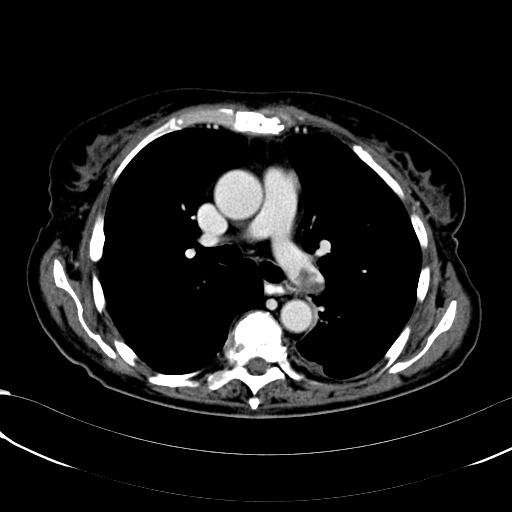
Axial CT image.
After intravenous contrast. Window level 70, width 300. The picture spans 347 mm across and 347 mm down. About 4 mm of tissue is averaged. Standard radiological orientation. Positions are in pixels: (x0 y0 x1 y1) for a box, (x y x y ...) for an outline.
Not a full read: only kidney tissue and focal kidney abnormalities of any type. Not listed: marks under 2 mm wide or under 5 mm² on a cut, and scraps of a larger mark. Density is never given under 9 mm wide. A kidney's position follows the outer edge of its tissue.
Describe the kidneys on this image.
The slice lies above the level of the kidneys, by about 12 cm; no kidney tissue is cut.